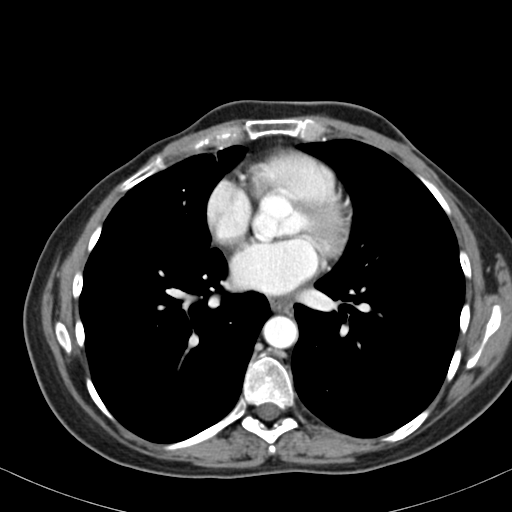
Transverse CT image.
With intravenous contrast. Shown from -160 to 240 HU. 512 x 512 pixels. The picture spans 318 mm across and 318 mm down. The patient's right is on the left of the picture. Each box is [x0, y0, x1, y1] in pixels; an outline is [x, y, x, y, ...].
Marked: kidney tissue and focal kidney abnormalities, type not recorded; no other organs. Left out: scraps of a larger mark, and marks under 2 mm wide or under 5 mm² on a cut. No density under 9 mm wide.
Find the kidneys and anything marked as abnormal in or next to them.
No kidney is on this slice, which lies roughly 11 cm above the level of the kidneys.